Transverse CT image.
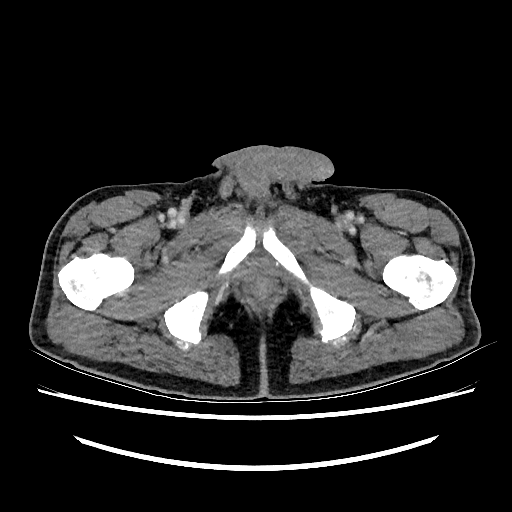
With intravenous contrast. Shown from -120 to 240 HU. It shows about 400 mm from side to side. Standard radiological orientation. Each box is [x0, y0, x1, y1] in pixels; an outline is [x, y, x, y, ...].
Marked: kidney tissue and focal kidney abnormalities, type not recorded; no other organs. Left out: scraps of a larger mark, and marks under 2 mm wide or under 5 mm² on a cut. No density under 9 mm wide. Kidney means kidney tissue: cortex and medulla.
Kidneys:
This slice is about 21 cm below the level of the kidneys and shows no kidney.